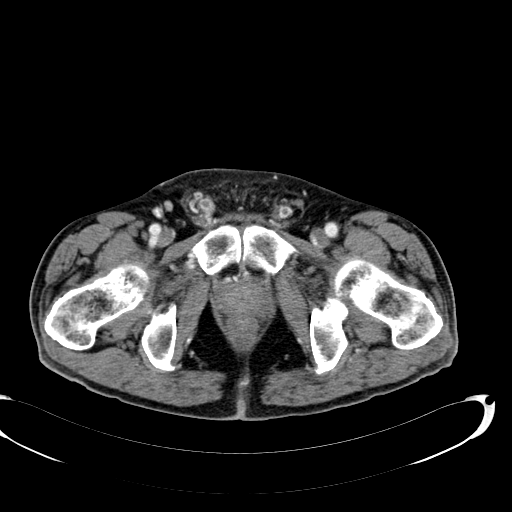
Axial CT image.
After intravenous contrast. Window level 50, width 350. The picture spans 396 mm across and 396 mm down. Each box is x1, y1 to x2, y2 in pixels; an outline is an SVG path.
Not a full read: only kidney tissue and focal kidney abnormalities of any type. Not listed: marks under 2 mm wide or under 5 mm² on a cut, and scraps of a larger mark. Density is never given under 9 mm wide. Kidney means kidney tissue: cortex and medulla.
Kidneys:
This slice is about 19 cm below the level of the kidney and shows no kidney.